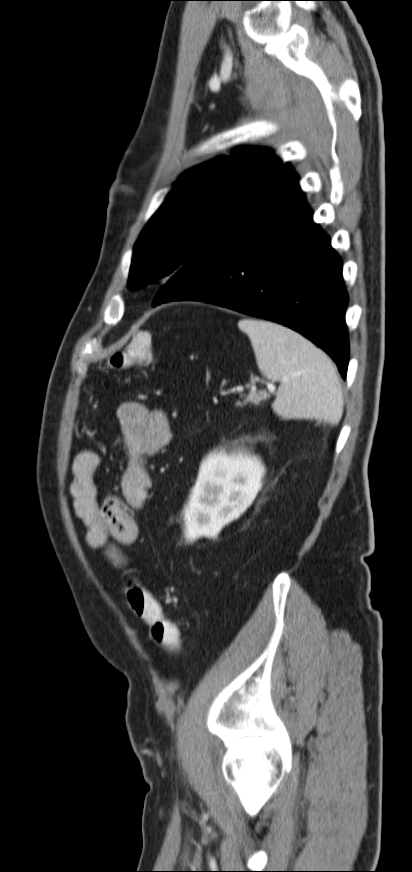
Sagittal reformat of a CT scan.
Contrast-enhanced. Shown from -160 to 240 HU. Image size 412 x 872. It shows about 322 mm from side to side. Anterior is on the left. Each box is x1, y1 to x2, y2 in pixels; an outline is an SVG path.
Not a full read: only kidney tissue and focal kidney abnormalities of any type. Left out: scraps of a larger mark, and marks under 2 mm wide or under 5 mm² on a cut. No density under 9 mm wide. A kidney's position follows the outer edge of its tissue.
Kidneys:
Left kidney tissue: outline M236 448H244L254 455H257L262 460L266 468V473L263 478L262 486L259 493L245 513L223 528L217 537L214 539L202 537L194 541H187L184 533L185 507L189 500L191 490L199 473V469L203 460L210 452L221 450L230 451Z.